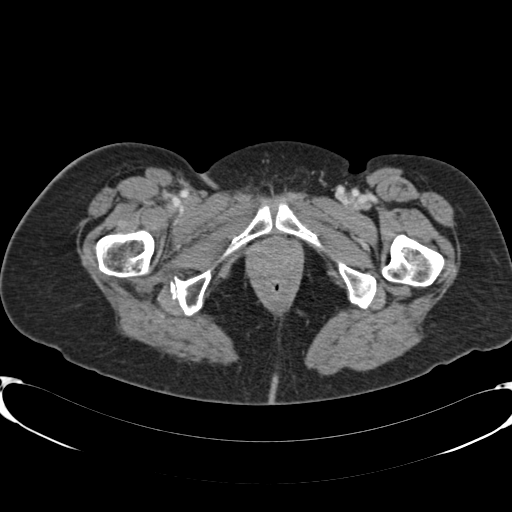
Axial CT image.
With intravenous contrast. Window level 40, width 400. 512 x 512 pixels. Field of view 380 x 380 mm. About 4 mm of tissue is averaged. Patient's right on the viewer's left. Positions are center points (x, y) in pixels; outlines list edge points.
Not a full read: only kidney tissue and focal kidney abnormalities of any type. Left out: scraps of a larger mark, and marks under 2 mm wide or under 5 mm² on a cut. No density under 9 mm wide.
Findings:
No kidney is on this slice, which lies about 20 cm below the level of the kidneys.